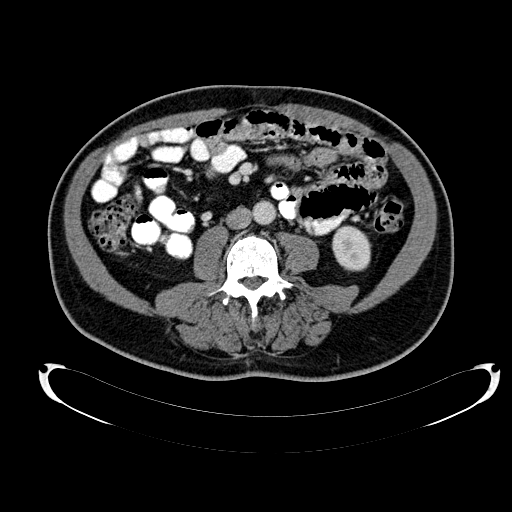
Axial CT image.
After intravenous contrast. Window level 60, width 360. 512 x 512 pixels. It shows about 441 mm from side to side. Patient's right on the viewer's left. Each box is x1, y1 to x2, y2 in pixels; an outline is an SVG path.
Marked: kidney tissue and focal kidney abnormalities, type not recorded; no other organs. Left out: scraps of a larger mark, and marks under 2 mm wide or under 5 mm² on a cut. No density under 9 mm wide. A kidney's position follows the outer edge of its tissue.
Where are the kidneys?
No right kidney on this image. Left kidney x1=330 y1=223 x2=372 y2=273; the slice crosses its lower pole.
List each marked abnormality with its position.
No focal lesion is recorded in the left kidney on this cut.